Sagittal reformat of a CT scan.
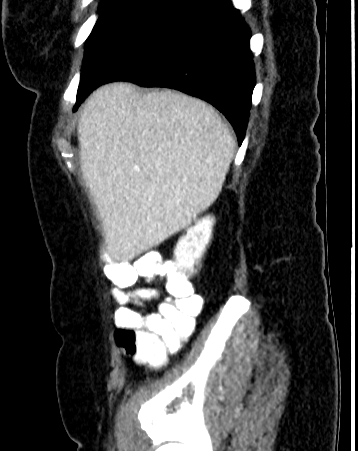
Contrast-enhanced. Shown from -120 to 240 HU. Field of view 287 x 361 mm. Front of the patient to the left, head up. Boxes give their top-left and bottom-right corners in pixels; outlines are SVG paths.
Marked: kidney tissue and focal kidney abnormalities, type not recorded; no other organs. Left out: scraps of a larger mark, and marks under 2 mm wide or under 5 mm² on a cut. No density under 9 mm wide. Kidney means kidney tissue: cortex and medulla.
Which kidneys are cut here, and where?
Right kidney tissue: outline M205 216L213 217V235L206 246L200 263L195 264L193 267L195 274L186 275L175 264V245L179 239L187 233V231L190 228Z.
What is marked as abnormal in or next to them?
Lesion of the right kidney, at x1=182 y1=230 x2=188 y2=236; under 5 mm on this cut.
The right kidney has a lesion of 8 x 6 mm, posterior lower pole, at x1=192 y1=262 x2=204 y2=273.